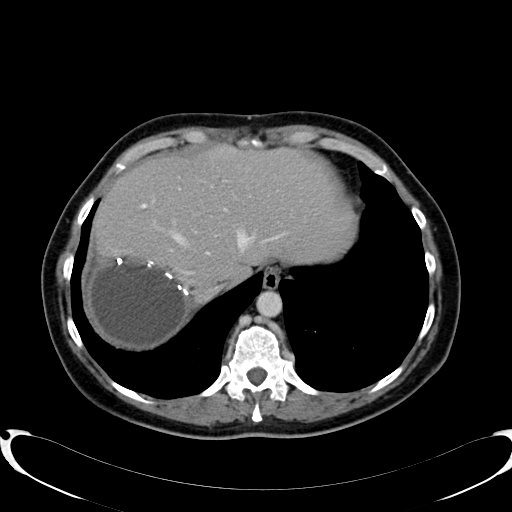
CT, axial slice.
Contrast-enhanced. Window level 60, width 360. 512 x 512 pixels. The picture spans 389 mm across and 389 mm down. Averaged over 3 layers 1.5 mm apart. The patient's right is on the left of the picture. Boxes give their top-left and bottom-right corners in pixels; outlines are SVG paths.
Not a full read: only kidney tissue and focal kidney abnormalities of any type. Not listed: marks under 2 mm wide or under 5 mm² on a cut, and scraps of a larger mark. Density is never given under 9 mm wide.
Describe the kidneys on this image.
This slice is about 3 cm above the level of the kidneys and shows no kidney.